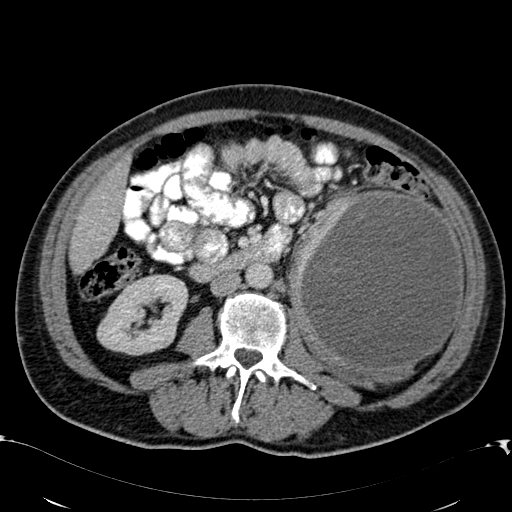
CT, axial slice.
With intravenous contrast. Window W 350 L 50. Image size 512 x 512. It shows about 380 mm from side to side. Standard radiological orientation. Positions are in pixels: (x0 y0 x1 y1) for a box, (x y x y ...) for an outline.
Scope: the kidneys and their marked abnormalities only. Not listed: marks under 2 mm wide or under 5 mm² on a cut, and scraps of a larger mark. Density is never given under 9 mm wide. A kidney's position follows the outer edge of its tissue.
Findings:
Right kidney tissue: (95 273 190 355). Left kidney tissue: outline (359 193 362 195 356 197 344 210 341 216 329 229 306 263 305 271 302 278 302 296 306 312 313 327 324 344 330 349 336 357 368 373 384 375 405 371 403 375 392 382 365 382 337 371 326 364 313 351 306 341 297 322 292 304 290 291 290 276 294 266 296 254 304 235 311 226 318 213 325 205 333 200).
Focal lesion of the left kidney, 136 x 119 mm, outline (378 192 410 194 440 211 450 225 454 236 458 242 464 264 462 300 453 329 444 345 437 353 427 358 412 369 408 371 385 375 364 372 335 357 330 350 324 345 313 328 306 313 302 297 302 277 305 270 306 262 329 228 355 197 363 194); mean about 15 HU, close to water in density.
No focal lesion is recorded in the right kidney on this cut.